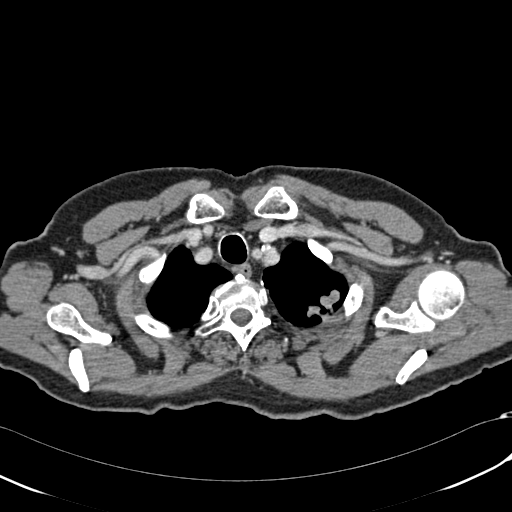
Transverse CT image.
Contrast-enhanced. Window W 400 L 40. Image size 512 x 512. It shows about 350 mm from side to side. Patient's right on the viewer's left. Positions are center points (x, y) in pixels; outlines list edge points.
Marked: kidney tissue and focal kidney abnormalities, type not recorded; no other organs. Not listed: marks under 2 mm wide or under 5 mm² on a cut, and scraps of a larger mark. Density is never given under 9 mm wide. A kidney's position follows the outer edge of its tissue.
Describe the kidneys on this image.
No kidney is on this slice, which lies roughly 25 cm above the level of the kidneys.